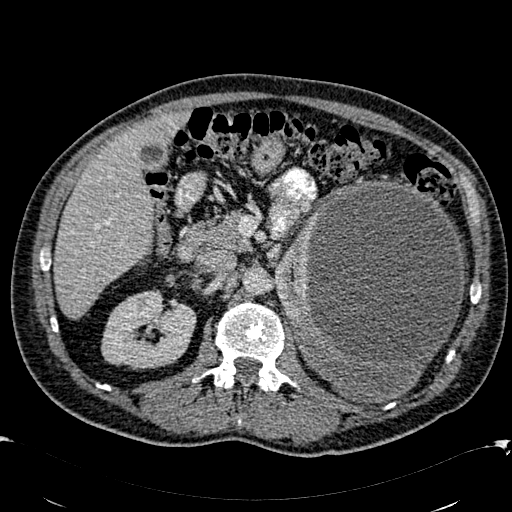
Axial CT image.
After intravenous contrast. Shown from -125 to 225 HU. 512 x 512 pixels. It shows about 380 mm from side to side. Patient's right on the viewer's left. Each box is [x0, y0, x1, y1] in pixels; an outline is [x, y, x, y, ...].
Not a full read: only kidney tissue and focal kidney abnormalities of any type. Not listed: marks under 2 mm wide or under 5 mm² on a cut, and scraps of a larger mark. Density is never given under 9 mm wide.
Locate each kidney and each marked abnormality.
The right renal parenchyma is at [100, 290, 198, 370]. Left kidney tissue: outline [323, 201, 324, 202, 319, 211, 317, 219, 307, 238, 306, 289, 311, 312, 325, 338, 332, 343, 339, 351, 346, 355, 372, 361, 388, 361, 412, 358, 437, 350, 429, 365, 412, 387, 405, 394, 397, 399, 382, 403, 364, 403, 345, 397, 341, 395, 343, 393, 337, 388, 307, 369, 299, 355, 291, 333, 285, 309, 283, 309, 283, 306, 278, 297, 276, 288, 276, 271, 278, 265, 280, 265, 294, 243, 305, 220, 316, 206].
Lesion of the left kidney, 139 by 124 mm, outline [364, 181, 387, 181, 417, 190, 437, 203, 449, 216, 449, 219, 452, 222, 452, 225, 454, 226, 455, 231, 458, 235, 459, 241, 462, 246, 465, 270, 465, 285, 462, 304, 457, 318, 455, 320, 455, 323, 447, 338, 436, 350, 428, 354, 413, 358, 389, 361, 371, 361, 345, 355, 338, 351, 331, 343, 325, 339, 311, 313, 306, 290, 306, 245, 308, 234, 317, 218, 319, 210, 323, 203, 334, 192, 344, 186]; attenuation near 15 HU, hypodense to the adjacent parenchyma (55 HU).
The right kidney shows no marked lesion here.